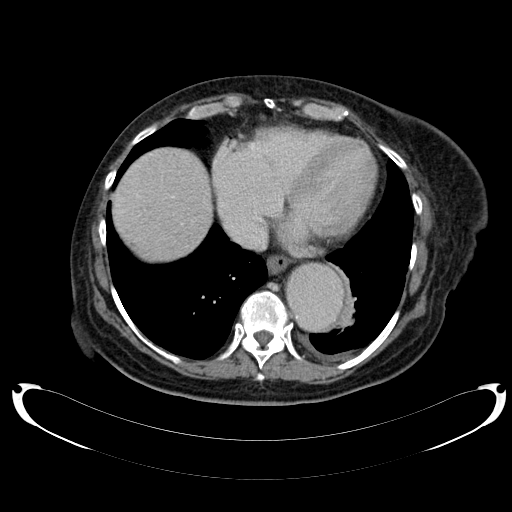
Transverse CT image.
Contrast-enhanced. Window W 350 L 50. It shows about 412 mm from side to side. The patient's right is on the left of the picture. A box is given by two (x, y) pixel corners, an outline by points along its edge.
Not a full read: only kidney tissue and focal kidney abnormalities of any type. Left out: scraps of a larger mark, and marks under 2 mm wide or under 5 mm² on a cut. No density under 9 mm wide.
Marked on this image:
This slice is roughly 7 cm above the level of the kidneys and shows no kidney.